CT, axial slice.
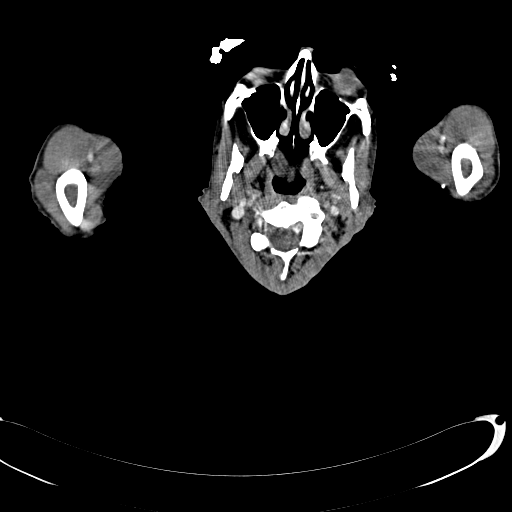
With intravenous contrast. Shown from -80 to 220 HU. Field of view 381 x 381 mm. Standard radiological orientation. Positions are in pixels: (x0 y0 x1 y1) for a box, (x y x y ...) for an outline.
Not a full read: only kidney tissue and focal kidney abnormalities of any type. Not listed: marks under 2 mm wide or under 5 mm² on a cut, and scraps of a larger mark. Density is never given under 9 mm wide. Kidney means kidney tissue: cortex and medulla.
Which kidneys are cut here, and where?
No kidney is on this slice, which lies about 42 cm above the level of the kidney.
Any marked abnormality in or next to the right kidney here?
No.
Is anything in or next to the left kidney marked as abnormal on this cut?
No.